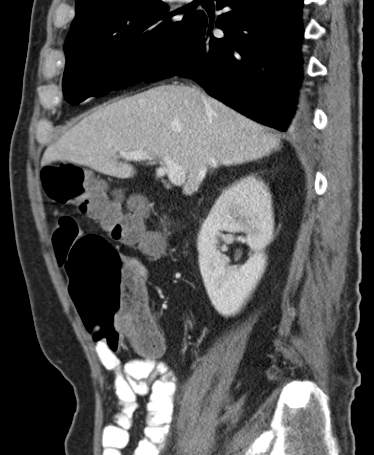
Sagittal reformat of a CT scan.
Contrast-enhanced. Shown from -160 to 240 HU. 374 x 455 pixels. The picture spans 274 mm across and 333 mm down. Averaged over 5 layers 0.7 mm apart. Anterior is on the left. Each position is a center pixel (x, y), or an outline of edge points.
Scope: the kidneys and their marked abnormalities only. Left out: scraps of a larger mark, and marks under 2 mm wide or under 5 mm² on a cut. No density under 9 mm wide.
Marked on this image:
Right kidney tissue: outline (252, 176) (258, 178) (267, 187) (269, 191) (272, 200) (272, 205) (274, 208) (275, 232) (264, 252) (264, 256) (266, 259) (265, 270) (259, 280) (258, 285) (252, 294) (245, 301) (237, 315) (224, 316) (221, 315) (214, 307) (205, 289) (202, 274) (199, 267) (200, 260) (197, 249) (197, 240) (200, 228) (203, 222) (208, 217) (216, 200) (228, 188) (237, 183) (241, 179).